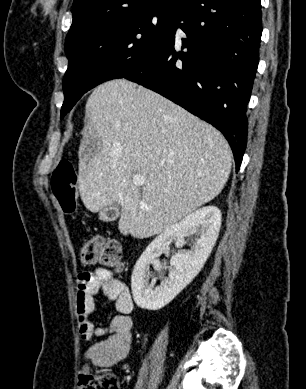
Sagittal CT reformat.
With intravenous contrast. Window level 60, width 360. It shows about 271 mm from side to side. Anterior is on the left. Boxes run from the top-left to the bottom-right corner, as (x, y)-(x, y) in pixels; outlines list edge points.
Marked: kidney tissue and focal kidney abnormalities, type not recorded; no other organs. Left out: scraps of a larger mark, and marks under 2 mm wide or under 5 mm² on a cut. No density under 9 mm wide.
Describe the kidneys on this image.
Right kidney tissue: outline (205, 206) (215, 206) (219, 208) (221, 210) (222, 222) (220, 233) (218, 235) (214, 248) (204, 266) (201, 268) (199, 273) (192, 281) (167, 305) (158, 310) (145, 310) (139, 307) (135, 301) (131, 290) (131, 276) (138, 259) (143, 254) (149, 243) (168, 227) (178, 223) (184, 217).
No focal abnormality is marked in the right kidney on this image.